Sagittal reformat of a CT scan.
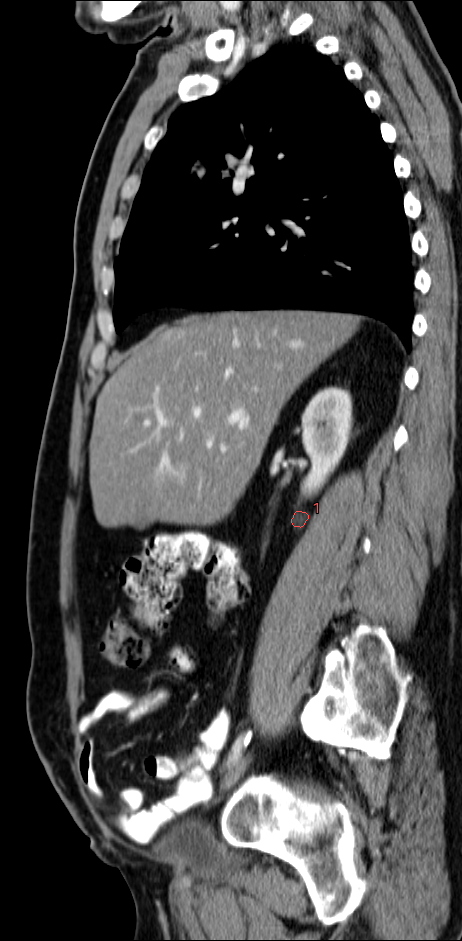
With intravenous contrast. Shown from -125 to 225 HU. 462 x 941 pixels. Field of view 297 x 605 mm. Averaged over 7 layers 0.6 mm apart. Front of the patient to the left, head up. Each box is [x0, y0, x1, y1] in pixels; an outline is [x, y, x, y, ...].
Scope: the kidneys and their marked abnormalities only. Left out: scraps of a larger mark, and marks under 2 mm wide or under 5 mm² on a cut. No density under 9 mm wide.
Right kidney tissue: [300, 386, 354, 497].
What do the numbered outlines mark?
1. The right kidney has a lesion of 10 x 8 mm, lower pole, on this cut it lies apart from the kidney tissue, which it reaches on other slices.